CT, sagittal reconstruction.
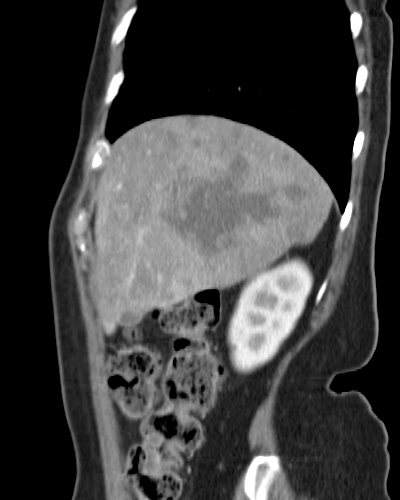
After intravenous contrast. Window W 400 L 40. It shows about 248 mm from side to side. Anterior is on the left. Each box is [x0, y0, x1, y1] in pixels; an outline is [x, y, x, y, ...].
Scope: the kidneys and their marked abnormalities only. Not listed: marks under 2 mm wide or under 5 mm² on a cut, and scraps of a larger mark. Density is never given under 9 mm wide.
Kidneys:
Right kidney tissue: outline [292, 259, 305, 264, 312, 276, 312, 286, 303, 311, 290, 334, 285, 340, 279, 344, 276, 353, 269, 361, 253, 370, 239, 370, 232, 361, 232, 347, 228, 339, 232, 317, 241, 294, 244, 288, 249, 283, 252, 282, 256, 276, 266, 273].
No focal abnormality is marked in the right kidney on this image.